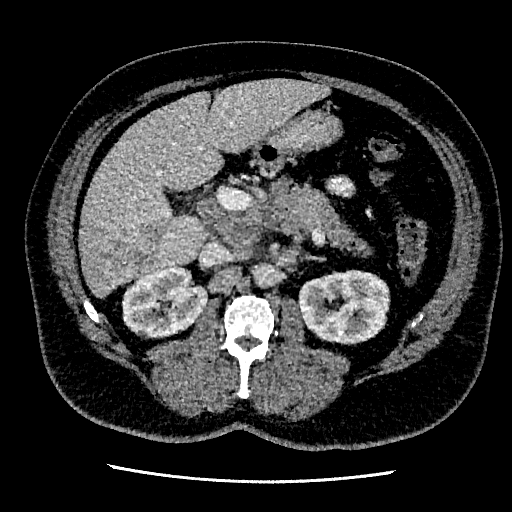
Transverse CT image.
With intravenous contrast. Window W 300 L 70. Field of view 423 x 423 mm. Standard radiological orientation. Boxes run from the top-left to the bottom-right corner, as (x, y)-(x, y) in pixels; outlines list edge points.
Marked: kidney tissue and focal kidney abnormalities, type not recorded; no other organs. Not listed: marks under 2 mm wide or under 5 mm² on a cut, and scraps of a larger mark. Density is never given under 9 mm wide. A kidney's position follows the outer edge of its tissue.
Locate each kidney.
Right kidney (120, 264)-(209, 340). The left renal parenchyma is at (297, 269)-(393, 346).
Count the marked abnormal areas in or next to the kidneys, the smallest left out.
One.
Lesion of the right kidney, posterolateral part, 8 x 6 mm, at (138, 330)-(149, 340).
No lesion is recorded in the left kidney on this cut.